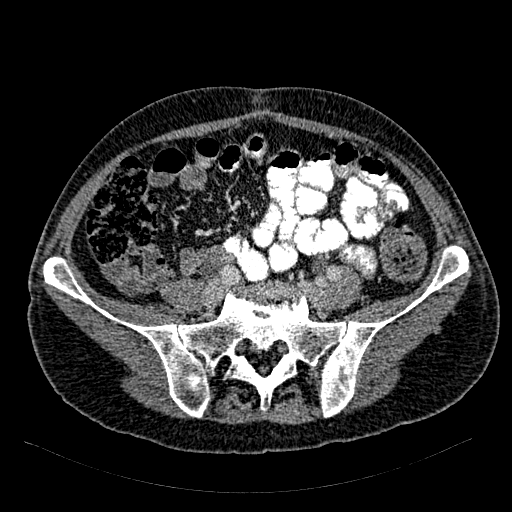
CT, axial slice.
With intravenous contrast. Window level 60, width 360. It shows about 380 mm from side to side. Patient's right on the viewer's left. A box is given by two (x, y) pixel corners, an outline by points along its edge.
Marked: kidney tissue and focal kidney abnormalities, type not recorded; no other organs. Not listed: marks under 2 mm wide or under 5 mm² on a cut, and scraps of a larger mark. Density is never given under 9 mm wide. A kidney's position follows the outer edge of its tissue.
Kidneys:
No kidney is on this slice, which lies roughly 5 cm below the level of the kidneys.